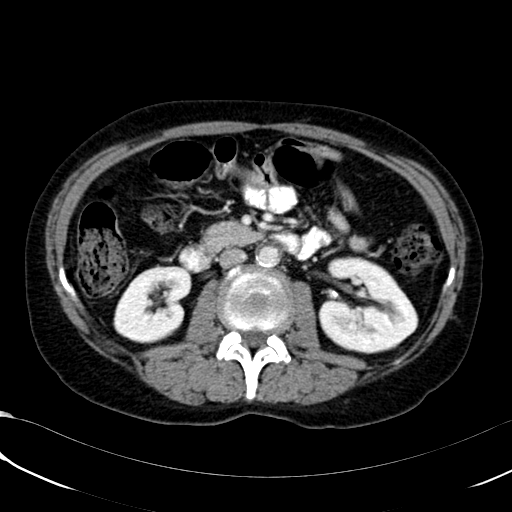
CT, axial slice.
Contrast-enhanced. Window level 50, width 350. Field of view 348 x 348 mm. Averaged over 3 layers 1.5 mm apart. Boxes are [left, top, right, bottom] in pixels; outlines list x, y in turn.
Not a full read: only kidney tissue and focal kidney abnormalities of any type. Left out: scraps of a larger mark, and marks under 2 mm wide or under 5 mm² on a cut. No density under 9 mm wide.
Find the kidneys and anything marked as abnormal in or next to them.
Right kidney [112, 265, 193, 345]. Left kidney tissue: [318, 257, 420, 355], cut through its interpolar region.
No focal abnormality is marked in either kidney on this image.